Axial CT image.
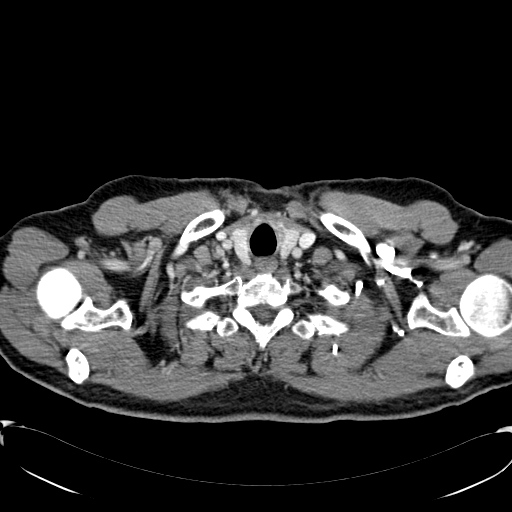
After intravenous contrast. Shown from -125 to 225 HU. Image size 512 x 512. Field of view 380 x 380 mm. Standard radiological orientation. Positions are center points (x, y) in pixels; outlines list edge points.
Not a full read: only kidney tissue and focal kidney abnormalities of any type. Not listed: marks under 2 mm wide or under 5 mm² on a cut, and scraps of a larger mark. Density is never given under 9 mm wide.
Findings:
The slice lies above the level of the kidney, by about 27 cm; no kidney tissue is cut.